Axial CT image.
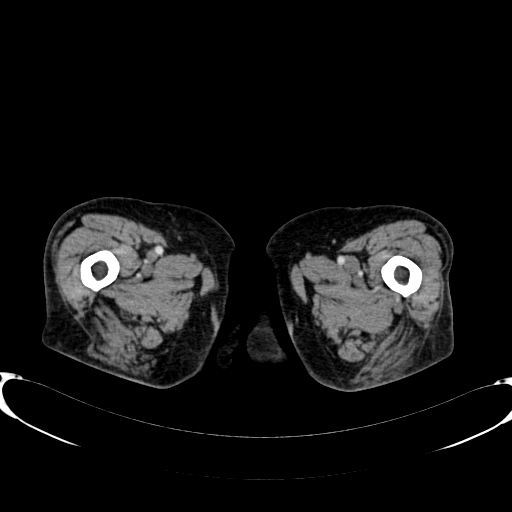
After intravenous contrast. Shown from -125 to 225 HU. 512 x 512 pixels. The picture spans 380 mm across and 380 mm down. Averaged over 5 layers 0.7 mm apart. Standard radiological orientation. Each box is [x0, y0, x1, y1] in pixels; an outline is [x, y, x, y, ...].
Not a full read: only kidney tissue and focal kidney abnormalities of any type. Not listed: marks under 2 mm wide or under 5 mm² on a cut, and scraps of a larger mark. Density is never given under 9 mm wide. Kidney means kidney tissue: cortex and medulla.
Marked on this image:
This slice is roughly 23 cm below the level of the kidney and shows no kidney.